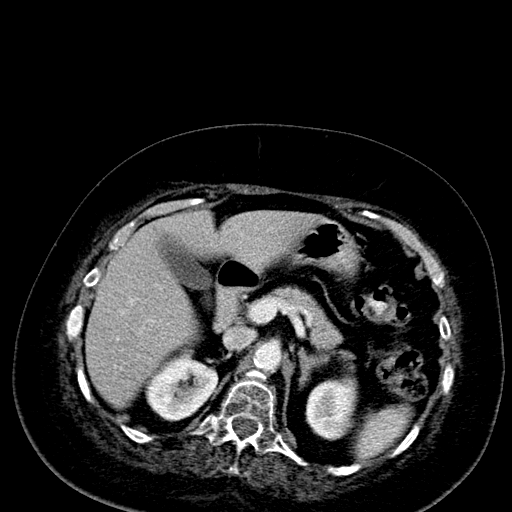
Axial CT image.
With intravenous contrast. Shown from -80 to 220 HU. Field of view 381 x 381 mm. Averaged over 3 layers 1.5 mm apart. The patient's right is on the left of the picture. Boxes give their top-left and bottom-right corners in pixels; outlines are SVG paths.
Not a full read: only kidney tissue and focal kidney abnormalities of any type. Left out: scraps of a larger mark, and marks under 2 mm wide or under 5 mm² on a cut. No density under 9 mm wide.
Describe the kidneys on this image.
The right renal parenchyma is at x1=146 y1=354 x2=220 y2=423, at the level of its upper third. Left kidney tissue: x1=304 y1=380 x2=357 y2=441, cut through its upper third.
No focal lesion is recorded in either kidney on this cut.